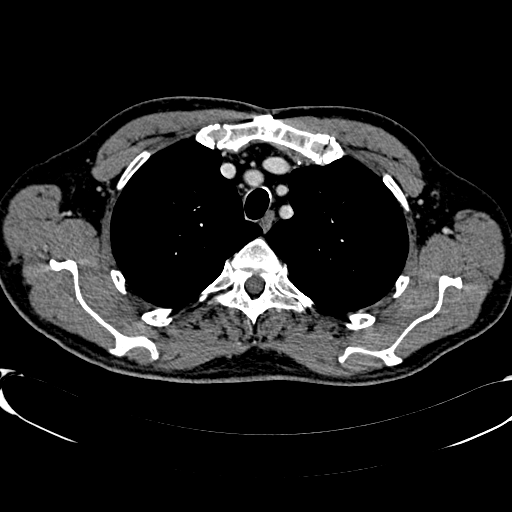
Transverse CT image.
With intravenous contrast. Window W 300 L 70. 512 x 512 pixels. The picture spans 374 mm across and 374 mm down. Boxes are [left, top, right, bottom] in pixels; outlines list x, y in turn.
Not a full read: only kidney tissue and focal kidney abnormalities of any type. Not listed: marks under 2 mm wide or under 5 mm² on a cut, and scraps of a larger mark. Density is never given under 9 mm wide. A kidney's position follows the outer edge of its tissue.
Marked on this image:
The slice lies above the level of the kidneys, by about 21 cm; no kidney tissue is cut.